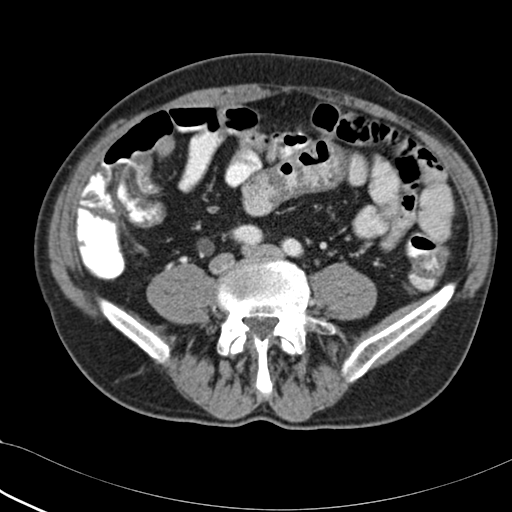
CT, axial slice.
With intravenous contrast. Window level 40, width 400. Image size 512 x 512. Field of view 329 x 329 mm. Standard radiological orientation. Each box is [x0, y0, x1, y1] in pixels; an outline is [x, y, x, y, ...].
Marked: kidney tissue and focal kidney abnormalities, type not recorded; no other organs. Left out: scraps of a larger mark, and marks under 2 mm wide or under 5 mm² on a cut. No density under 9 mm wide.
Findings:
No kidney is on this slice, which lies about 4 cm below the level of the kidney.